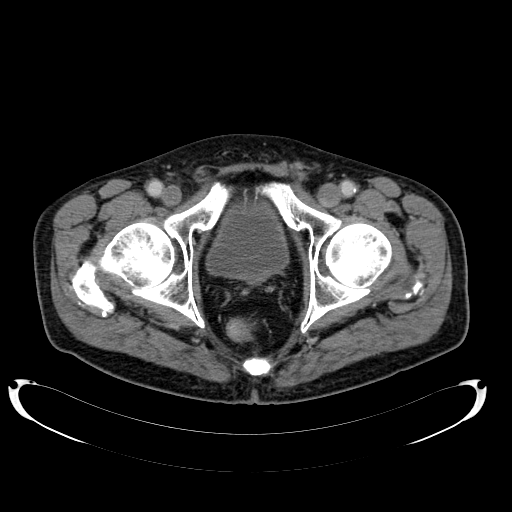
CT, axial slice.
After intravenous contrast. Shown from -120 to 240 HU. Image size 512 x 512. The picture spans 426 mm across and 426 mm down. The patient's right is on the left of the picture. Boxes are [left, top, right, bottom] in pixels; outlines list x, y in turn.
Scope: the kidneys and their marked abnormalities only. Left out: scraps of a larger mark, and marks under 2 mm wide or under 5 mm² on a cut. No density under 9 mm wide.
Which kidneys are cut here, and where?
This slice is about 16 cm below the level of the kidneys and shows no kidney.
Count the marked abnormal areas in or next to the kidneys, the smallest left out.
None.